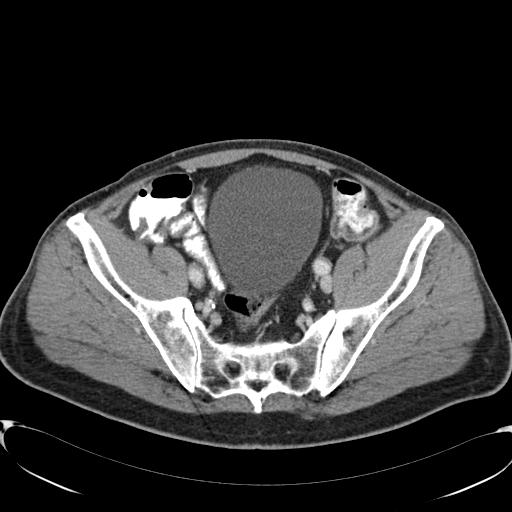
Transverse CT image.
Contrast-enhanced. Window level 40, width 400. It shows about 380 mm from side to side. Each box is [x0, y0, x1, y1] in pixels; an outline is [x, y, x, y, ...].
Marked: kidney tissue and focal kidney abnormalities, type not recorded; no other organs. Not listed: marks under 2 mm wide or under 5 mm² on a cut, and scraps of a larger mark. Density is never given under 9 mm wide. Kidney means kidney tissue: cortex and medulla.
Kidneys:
This slice is about 11 cm below the level of the kidney and shows no kidney.